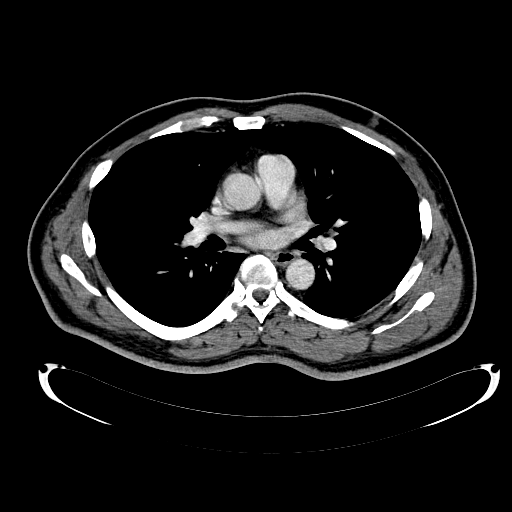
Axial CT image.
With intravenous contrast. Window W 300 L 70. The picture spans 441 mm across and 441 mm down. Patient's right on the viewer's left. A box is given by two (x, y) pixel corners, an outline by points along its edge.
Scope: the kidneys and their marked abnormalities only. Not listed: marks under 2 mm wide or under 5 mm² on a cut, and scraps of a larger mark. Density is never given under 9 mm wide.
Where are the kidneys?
The slice lies above the level of the kidneys, by roughly 12 cm; no kidney tissue is cut.
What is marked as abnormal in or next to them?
None.